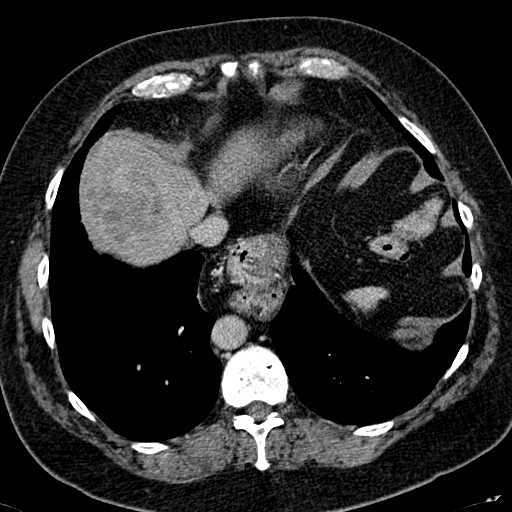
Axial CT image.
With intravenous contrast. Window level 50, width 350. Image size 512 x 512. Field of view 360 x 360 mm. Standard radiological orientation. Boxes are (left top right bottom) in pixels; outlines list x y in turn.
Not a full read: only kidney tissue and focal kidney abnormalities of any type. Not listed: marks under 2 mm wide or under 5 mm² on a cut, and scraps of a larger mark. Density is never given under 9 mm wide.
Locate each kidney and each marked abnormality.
No kidney is on this slice, which lies about 5 cm above the level of the kidneys.